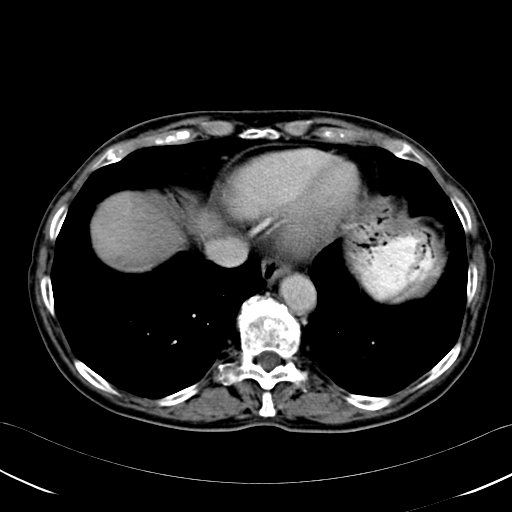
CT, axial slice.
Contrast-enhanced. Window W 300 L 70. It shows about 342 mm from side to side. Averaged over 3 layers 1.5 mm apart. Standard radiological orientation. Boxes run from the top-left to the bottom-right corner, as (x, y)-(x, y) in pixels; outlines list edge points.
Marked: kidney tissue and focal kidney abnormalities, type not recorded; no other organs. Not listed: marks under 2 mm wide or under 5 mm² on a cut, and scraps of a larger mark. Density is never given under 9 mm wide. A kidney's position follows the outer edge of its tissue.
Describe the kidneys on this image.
The slice lies above the level of the kidneys, by roughly 6 cm; no kidney tissue is cut.